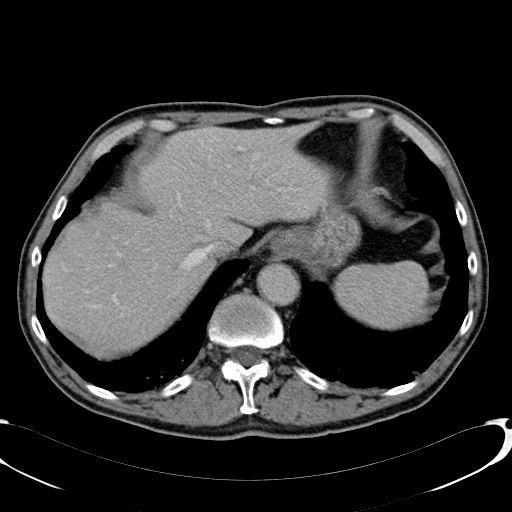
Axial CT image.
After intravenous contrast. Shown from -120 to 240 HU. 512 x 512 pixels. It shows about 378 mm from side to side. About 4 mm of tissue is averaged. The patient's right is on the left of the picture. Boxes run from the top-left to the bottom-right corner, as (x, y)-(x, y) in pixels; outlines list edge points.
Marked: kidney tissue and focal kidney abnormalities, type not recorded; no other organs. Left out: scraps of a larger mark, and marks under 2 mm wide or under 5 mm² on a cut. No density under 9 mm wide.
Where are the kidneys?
This slice is about 3 cm above the level of the kidneys and shows no kidney.
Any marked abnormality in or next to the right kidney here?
No.
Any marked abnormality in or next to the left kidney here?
No.